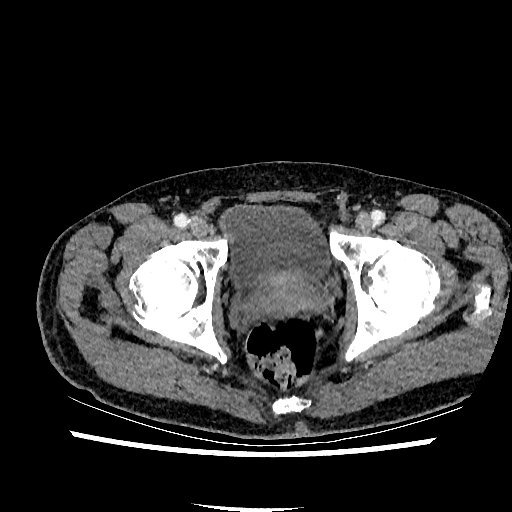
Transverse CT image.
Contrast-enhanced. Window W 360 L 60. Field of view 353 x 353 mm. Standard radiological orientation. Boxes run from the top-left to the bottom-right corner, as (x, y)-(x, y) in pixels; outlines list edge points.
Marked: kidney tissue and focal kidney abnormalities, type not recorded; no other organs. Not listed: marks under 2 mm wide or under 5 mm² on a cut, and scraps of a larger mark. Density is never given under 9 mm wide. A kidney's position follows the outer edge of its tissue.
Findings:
The slice lies below the level of the kidneys, by roughly 18 cm; no kidney tissue is cut.